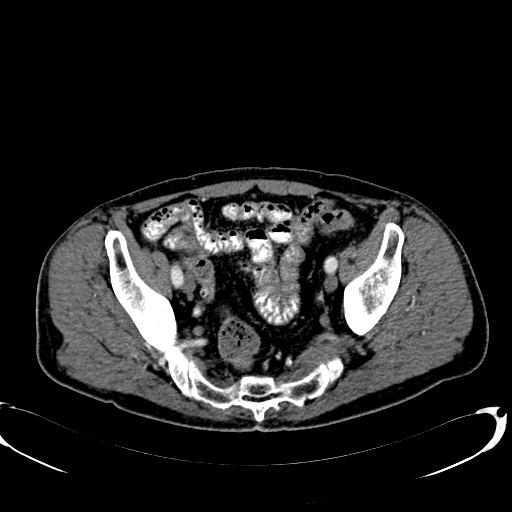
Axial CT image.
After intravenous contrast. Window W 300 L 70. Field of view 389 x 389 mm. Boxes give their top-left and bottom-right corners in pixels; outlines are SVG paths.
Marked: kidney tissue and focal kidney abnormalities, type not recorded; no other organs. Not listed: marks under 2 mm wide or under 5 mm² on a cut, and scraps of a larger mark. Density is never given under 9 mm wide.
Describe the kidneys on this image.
No kidney is on this slice, which lies about 12 cm below the level of the kidney.